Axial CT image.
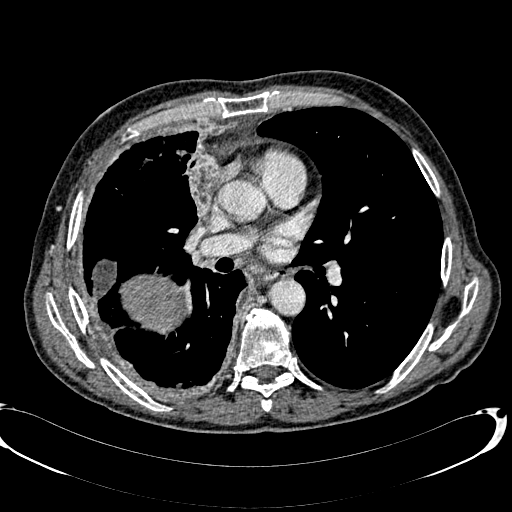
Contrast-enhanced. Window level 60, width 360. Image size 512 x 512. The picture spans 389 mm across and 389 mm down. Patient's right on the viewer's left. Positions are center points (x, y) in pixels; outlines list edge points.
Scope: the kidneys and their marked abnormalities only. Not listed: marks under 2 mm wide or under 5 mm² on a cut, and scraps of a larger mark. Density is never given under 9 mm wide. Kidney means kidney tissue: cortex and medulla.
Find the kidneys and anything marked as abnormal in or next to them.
This slice is roughly 14 cm above the level of the kidney and shows no kidney.